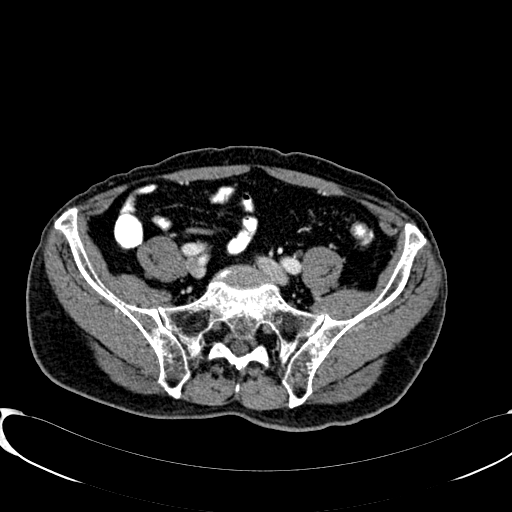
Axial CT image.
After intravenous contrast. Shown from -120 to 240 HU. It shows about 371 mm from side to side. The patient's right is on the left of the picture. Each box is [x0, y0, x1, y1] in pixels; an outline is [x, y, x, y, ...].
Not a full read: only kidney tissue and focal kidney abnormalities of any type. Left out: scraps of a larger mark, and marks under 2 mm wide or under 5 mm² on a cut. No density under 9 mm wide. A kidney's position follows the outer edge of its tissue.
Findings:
No kidney is on this slice, which lies about 9 cm below the level of the kidneys.